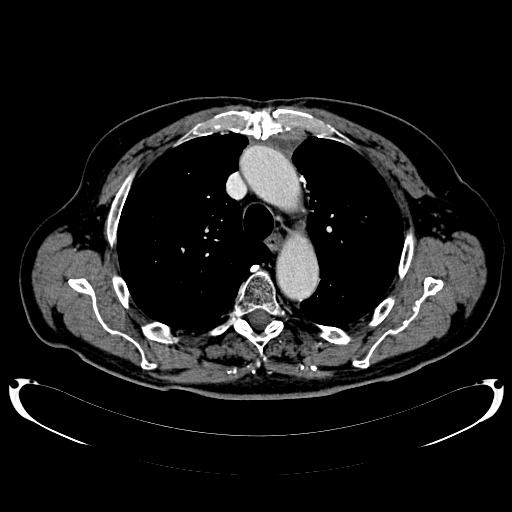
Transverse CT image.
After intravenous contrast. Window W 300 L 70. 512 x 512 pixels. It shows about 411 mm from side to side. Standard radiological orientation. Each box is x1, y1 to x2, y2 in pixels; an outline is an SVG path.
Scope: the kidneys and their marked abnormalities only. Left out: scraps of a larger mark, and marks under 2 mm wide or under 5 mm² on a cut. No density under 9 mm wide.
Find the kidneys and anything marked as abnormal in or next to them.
No kidney is on this slice, which lies roughly 20 cm above the level of the kidneys.